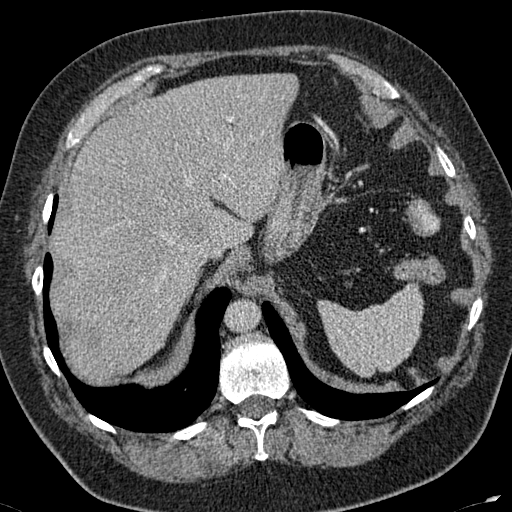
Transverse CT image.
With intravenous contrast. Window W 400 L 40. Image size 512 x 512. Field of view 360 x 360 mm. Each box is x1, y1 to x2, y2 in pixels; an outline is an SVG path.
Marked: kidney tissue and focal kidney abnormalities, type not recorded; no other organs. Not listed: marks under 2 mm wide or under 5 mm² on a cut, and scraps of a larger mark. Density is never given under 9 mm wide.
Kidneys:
The slice lies above the level of the kidneys, by less than 3 cm; no kidney tissue is cut.